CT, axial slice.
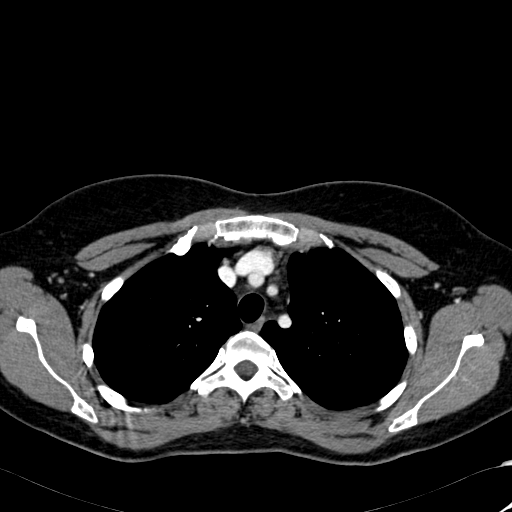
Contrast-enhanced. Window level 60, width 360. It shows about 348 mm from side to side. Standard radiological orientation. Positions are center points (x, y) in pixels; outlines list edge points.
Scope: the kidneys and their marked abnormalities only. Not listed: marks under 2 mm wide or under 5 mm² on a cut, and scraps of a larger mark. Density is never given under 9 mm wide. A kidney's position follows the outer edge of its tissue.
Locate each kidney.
This slice is about 20 cm above the level of the kidneys and shows no kidney.
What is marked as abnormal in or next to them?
None.